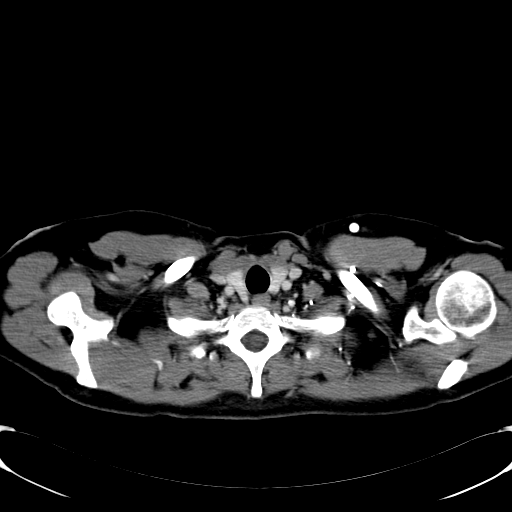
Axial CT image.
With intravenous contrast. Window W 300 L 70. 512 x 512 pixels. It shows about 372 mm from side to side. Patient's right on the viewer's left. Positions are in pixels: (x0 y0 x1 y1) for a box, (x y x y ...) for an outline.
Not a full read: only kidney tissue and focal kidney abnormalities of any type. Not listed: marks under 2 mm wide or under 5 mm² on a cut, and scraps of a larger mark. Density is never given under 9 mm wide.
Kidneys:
No kidney is on this slice, which lies about 22 cm above the level of the kidneys.